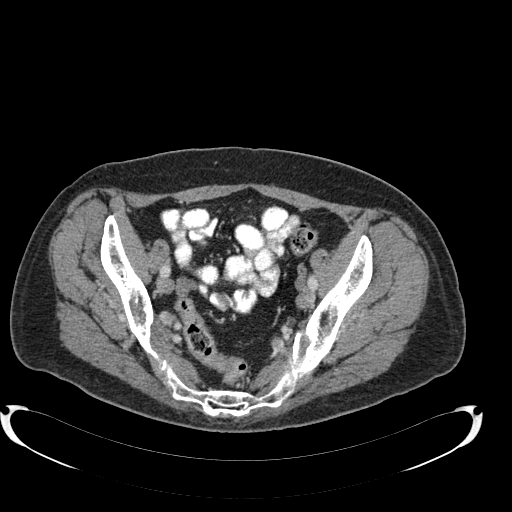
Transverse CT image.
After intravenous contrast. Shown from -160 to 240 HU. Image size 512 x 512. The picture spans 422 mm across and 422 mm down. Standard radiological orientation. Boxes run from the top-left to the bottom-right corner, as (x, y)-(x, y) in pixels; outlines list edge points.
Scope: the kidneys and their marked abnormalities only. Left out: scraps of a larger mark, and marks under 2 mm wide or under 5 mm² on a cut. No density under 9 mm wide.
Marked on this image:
No kidney is on this slice, which lies about 12 cm below the level of the kidneys.